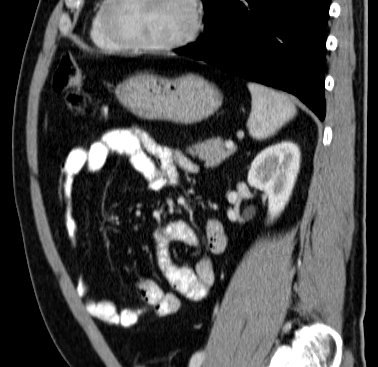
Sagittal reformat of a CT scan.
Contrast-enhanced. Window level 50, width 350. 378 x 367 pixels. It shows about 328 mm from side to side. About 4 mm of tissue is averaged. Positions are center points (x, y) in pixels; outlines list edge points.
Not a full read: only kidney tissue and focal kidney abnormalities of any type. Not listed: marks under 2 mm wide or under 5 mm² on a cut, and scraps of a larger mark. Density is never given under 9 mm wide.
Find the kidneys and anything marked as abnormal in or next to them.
Left kidney tissue: outline (281, 142) (293, 142) (299, 147) (301, 154) (301, 163) (293, 189) (286, 206) (274, 220) (270, 220) (268, 216) (268, 197) (263, 193) (262, 189) (257, 189) (249, 184) (248, 172) (253, 160) (263, 149) (270, 145) (278, 144).
The left kidney shows no marked focal lesion here.